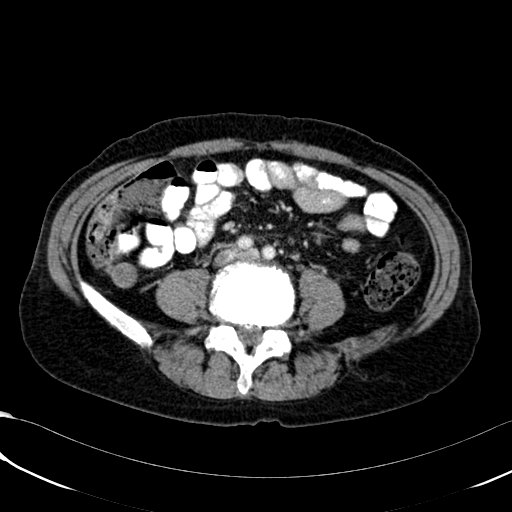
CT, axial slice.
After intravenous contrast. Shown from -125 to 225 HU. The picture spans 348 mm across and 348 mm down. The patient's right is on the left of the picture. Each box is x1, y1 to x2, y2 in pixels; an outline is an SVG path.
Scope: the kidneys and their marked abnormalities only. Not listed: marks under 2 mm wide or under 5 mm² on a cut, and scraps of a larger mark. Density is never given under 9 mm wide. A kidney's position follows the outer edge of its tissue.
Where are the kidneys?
No kidney is on this slice, which lies less than 3 cm below the level of the kidneys.
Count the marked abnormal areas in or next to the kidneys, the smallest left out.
None.